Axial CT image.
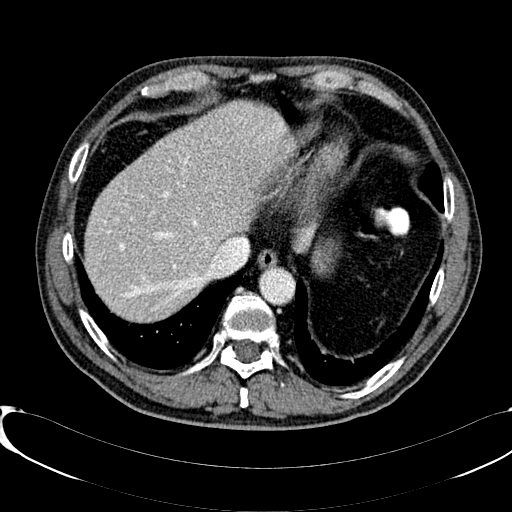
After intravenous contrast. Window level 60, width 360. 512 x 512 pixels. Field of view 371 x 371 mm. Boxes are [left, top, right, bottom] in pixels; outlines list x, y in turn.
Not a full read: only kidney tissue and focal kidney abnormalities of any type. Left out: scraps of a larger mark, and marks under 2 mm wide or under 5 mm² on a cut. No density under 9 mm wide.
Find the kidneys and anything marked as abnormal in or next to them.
This slice is about 6 cm above the level of the kidneys and shows no kidney.